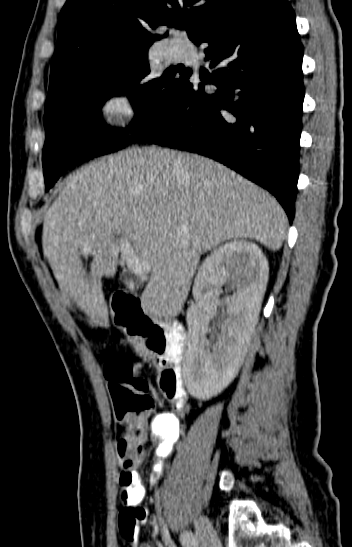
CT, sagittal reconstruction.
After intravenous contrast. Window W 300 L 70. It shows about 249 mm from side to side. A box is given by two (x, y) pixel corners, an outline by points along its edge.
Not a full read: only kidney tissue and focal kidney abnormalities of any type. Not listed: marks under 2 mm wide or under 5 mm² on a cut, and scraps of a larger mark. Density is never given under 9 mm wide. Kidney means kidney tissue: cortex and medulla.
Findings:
The right renal parenchyma is at (180, 240)-(271, 403).
The right kidney shows no marked focal lesion here.